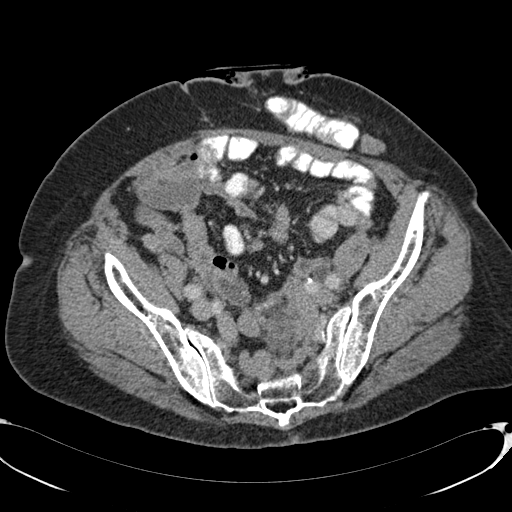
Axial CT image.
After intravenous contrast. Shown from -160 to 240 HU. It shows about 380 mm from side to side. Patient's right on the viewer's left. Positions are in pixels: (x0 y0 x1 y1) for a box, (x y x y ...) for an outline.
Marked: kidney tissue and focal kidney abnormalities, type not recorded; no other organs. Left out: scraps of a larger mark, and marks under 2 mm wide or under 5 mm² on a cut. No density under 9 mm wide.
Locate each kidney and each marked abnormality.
This slice is roughly 6 cm below the level of the kidneys and shows no kidney.